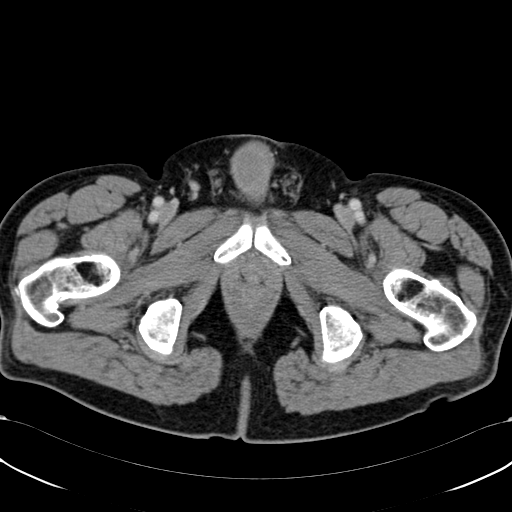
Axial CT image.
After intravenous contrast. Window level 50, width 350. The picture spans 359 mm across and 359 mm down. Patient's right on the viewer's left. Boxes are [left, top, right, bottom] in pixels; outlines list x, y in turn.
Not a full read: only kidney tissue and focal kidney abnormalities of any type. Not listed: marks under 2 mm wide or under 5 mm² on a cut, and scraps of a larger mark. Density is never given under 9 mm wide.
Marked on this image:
This slice is about 19 cm below the level of the kidneys and shows no kidney.